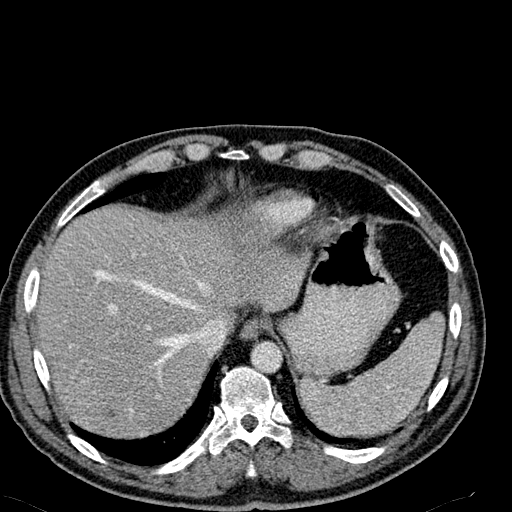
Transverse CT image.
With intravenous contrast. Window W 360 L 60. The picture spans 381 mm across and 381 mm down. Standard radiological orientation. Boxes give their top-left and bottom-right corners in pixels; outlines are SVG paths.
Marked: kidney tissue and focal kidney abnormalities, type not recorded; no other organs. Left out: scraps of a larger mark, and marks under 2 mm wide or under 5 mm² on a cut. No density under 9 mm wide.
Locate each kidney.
This slice is about 5 cm above the level of the kidneys and shows no kidney.
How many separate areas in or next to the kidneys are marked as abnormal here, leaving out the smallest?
None.